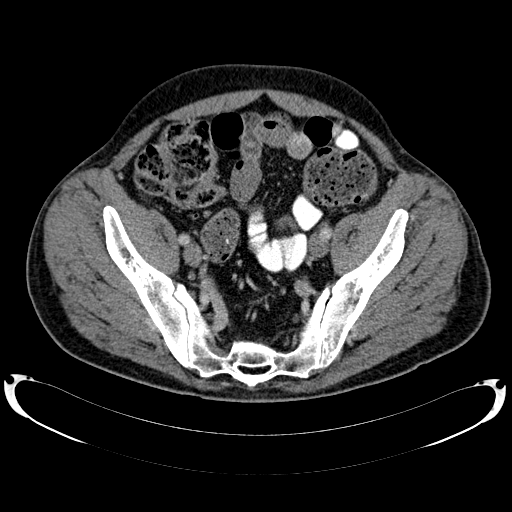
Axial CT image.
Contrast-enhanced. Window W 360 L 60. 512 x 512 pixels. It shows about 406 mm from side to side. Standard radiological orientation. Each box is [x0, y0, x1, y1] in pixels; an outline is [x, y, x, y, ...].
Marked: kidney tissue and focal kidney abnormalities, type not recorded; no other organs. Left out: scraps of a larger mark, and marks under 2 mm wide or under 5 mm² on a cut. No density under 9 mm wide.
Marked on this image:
The slice lies below the level of the kidneys, by about 11 cm; no kidney tissue is cut.